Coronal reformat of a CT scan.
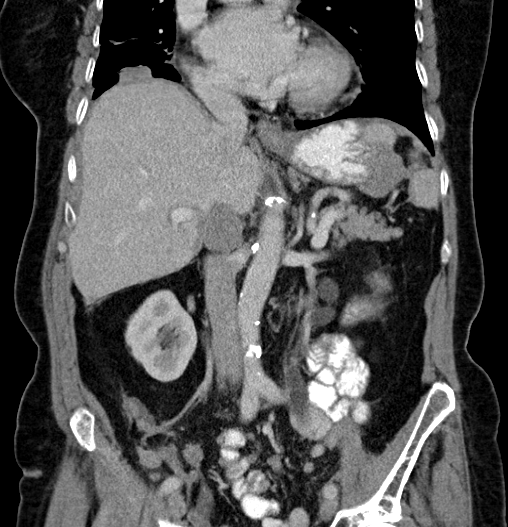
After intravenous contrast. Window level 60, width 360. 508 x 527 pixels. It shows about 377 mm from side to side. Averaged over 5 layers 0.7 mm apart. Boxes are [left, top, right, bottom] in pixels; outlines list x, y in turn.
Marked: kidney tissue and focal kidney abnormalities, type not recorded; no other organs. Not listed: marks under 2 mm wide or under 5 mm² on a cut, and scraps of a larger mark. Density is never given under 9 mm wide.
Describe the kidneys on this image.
Right kidney tissue: [124, 288, 200, 384]. Left kidney tissue: in two parts, [362, 299, 384, 314] and outline [375, 274, 382, 274, 386, 276, 389, 280, 390, 288, 387, 292, 377, 293, 374, 291, 371, 284, 371, 280, 373, 275].
No focal abnormality is marked in either kidney on this image.